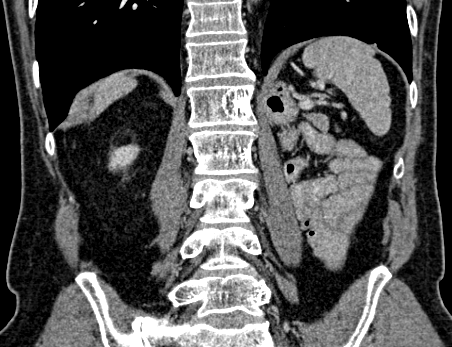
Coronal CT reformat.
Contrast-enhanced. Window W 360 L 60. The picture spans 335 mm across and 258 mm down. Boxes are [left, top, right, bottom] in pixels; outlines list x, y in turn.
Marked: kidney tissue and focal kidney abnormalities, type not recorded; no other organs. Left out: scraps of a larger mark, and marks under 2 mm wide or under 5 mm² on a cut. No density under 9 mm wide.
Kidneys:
Right kidney [108, 142, 139, 174]. No left kidney on this image.
No focal abnormality is marked in the right kidney on this image.